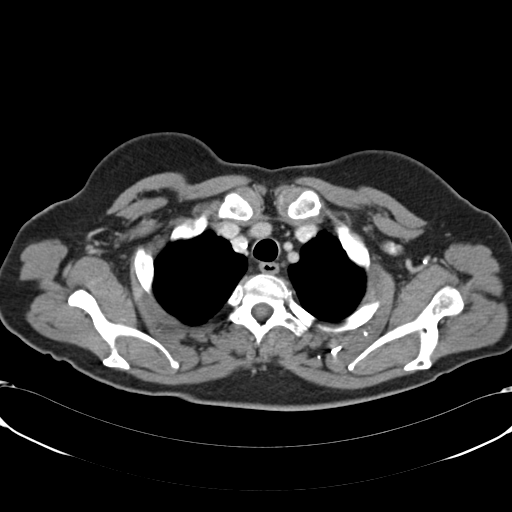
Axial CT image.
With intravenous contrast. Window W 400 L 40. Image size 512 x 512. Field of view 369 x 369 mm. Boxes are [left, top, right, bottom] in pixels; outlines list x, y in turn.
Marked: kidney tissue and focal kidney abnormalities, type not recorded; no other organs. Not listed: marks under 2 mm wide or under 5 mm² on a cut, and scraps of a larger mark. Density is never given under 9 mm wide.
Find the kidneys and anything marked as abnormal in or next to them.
The slice lies above the level of the kidneys, by about 22 cm; no kidney tissue is cut.